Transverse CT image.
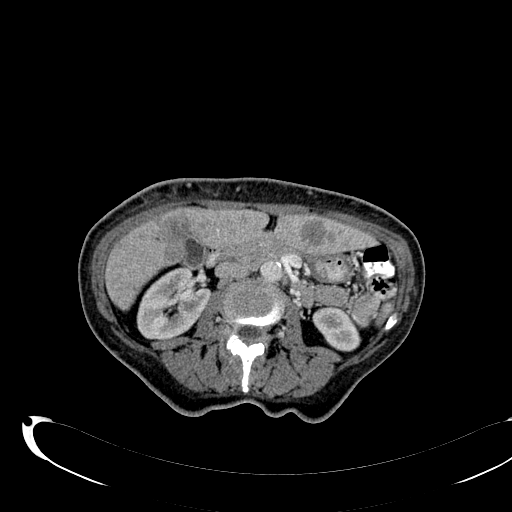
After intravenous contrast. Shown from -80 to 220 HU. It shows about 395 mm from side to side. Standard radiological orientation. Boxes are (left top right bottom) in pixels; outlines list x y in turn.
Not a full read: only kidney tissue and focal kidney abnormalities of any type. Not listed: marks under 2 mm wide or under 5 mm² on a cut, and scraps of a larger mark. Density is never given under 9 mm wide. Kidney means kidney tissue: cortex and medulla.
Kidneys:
The right renal parenchyma is at (136 267 212 340), at the level of its interpolar region. Left kidney (312 308 361 352); the slice crosses its lower pole.
No focal lesion is recorded in either kidney on this cut.